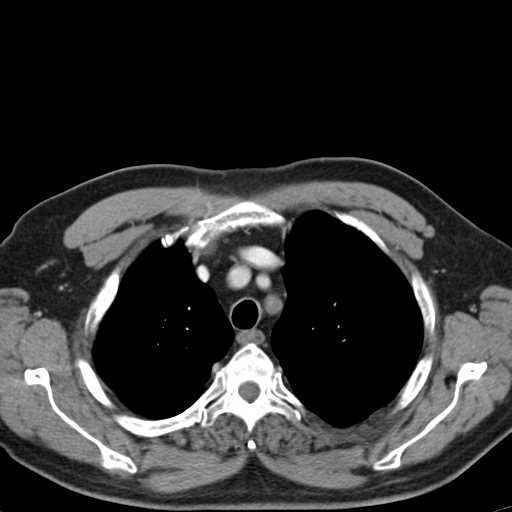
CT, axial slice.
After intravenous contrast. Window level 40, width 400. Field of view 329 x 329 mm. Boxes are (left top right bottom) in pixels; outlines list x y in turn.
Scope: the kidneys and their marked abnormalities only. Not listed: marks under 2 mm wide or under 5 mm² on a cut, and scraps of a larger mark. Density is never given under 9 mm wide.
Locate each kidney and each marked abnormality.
No kidney is on this slice, which lies roughly 18 cm above the level of the kidneys.